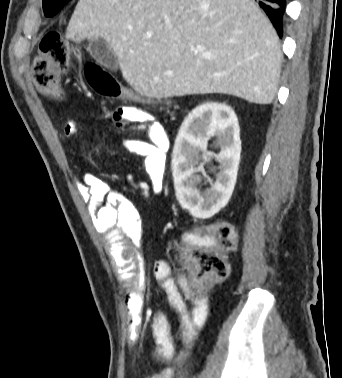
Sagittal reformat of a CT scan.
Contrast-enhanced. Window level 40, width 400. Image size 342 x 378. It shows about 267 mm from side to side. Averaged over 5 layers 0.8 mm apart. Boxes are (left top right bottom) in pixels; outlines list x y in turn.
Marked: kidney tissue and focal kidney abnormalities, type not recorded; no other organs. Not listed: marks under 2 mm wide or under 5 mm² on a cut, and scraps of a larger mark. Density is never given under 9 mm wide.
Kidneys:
Right kidney (168 100 244 221).
No focal lesion is recorded in the right kidney on this cut.